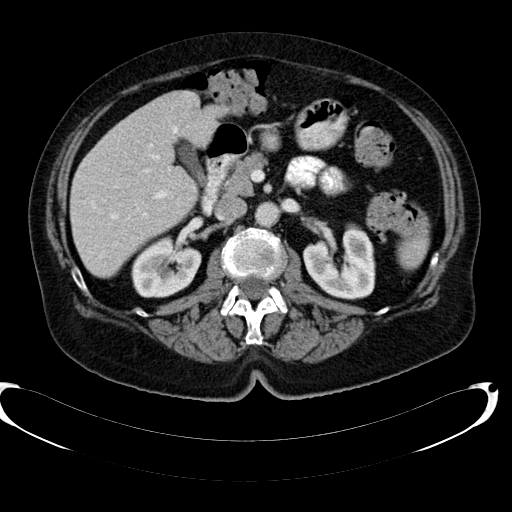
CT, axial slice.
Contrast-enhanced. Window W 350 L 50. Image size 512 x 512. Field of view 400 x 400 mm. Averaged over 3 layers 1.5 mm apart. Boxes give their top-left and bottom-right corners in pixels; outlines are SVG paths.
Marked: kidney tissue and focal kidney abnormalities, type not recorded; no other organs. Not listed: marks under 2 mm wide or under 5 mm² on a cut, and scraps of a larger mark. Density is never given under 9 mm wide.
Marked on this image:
Right kidney x1=130 y1=235 x2=203 y2=300. Left kidney x1=301 y1=223 x2=377 y2=300.
- Lesion of the left kidney, at x1=357 y1=243 x2=366 y2=251; only its edge is cut here.
The right kidney shows no marked lesion here.